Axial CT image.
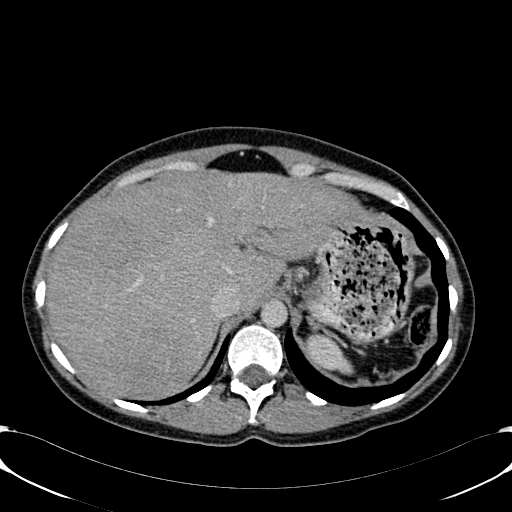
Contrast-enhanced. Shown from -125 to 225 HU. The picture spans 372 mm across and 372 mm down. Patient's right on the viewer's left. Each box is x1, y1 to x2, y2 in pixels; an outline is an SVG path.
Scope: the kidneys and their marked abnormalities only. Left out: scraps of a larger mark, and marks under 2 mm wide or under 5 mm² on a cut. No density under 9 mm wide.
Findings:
The right kidney is not seen on this cut. Left kidney x1=303 y1=334 x2=356 y2=376, cut through its upper pole.
No lesion is recorded in the left kidney on this cut.